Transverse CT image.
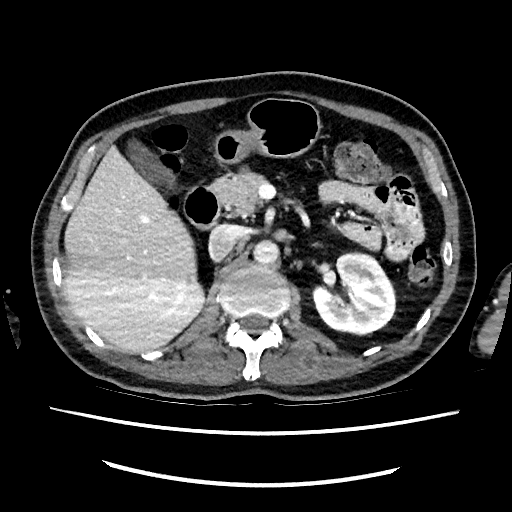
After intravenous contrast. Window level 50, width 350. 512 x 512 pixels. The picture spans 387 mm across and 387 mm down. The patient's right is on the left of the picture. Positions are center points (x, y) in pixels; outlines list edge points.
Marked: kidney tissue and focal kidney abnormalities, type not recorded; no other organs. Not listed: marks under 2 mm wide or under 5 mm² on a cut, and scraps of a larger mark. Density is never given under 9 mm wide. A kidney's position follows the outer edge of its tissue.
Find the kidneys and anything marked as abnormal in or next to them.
The right kidney is absent. Left kidney tissue: outline (344, 254) (366, 254) (371, 256) (380, 265) (389, 282) (394, 287) (395, 307) (392, 318) (389, 320) (388, 323) (383, 325) (381, 328) (377, 329) (376, 331) (370, 332) (369, 334) (359, 335) (332, 328) (326, 324) (320, 317) (315, 305) (313, 291) (317, 286) (323, 286) (346, 305) (350, 305) (354, 302) (355, 297) (350, 286) (340, 277) (336, 268) (337, 259); the slice crosses its mid portion.